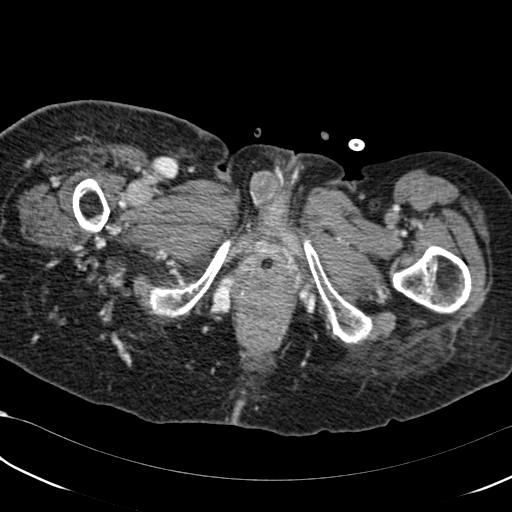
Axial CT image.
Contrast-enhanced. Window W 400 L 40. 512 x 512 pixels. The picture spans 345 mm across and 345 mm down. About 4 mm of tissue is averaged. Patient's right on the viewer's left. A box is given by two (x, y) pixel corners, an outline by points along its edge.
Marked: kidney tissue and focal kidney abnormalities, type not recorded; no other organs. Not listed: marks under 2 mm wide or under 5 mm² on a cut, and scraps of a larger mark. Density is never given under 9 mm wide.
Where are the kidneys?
No kidney is on this slice, which lies roughly 24 cm below the level of the kidney.
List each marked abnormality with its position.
None.